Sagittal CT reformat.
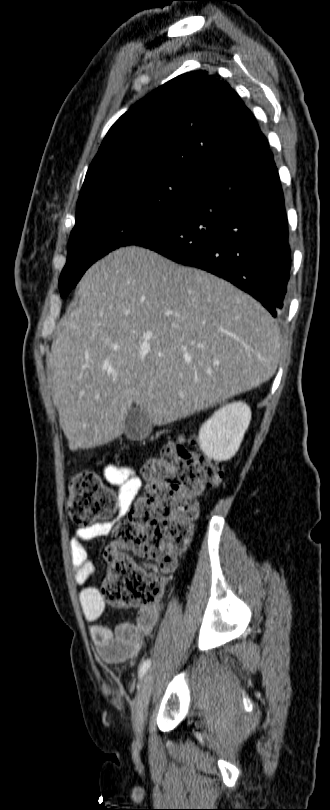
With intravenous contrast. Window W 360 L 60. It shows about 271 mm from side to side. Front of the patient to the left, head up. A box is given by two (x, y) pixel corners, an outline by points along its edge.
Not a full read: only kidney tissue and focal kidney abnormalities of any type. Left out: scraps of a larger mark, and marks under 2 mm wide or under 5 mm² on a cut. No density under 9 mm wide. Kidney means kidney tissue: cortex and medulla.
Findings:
The right renal parenchyma is at (196, 402)-(253, 461).
No focal abnormality is marked in the right kidney on this image.